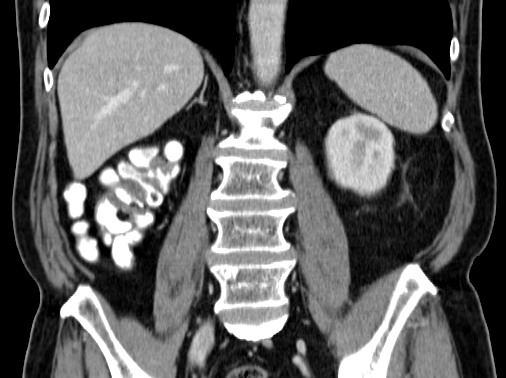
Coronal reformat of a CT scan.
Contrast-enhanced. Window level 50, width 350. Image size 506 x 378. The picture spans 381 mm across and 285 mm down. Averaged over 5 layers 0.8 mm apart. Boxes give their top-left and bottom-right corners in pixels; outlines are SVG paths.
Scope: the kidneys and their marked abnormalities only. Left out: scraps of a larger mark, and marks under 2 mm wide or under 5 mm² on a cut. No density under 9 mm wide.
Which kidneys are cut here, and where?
No right kidney on this image. Left kidney x1=324 y1=110 x2=397 y2=196.
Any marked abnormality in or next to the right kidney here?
No.
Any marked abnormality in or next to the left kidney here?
No. No focal abnormality is recorded in the left kidney on this cut.